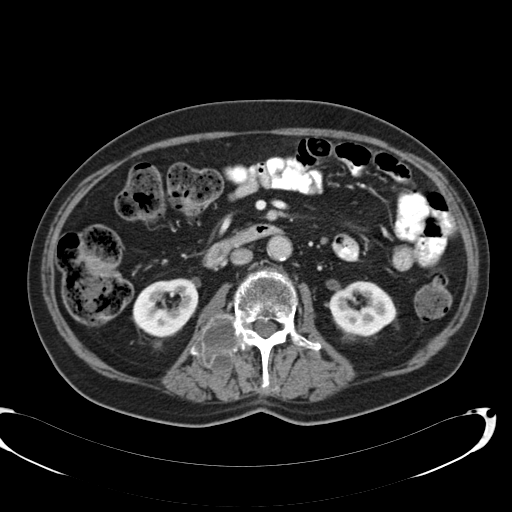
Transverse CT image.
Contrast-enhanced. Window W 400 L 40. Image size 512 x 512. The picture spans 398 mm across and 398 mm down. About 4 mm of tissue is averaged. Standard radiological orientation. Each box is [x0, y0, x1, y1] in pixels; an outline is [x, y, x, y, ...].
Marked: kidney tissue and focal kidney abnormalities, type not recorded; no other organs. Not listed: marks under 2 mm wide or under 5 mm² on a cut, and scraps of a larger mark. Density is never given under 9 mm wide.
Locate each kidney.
The right renal parenchyma is at [131, 277, 200, 340]. The left renal parenchyma is at [328, 279, 398, 337].
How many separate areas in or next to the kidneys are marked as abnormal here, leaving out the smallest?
One.
Focal lesion of the left kidney, at [343, 334, 355, 342]; seen only at its margin on this cut.
The right kidney shows no marked focal lesion here.